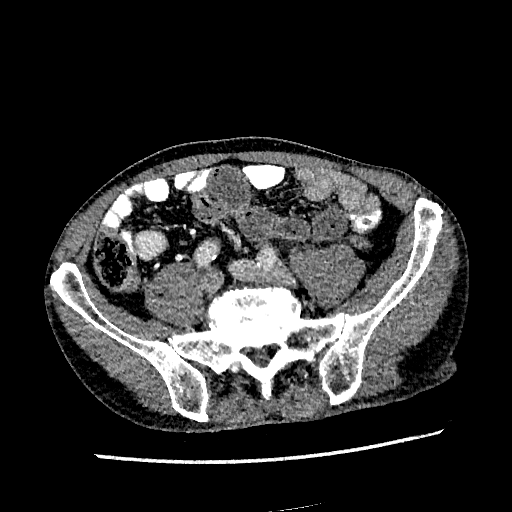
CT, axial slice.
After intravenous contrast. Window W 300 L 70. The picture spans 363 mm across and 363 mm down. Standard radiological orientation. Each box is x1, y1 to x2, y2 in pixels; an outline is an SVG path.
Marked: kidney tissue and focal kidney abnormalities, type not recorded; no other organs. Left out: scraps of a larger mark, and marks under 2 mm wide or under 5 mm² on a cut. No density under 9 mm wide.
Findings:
The slice lies below the level of the kidneys, by about 4 cm; no kidney tissue is cut.